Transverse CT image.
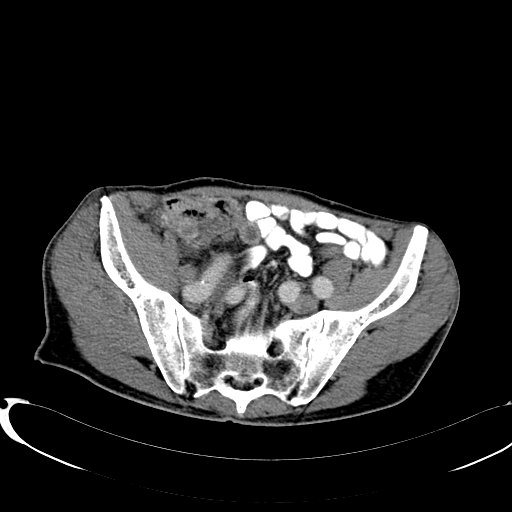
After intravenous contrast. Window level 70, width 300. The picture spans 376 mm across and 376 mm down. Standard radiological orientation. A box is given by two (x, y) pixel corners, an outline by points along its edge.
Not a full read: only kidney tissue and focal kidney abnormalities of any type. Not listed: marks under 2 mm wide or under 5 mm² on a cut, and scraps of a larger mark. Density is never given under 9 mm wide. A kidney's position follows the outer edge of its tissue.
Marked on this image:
This slice is about 11 cm below the level of the kidneys and shows no kidney.